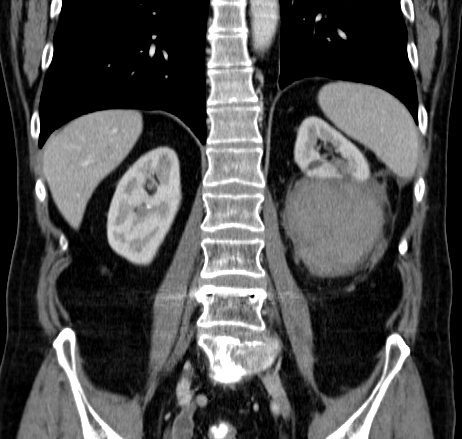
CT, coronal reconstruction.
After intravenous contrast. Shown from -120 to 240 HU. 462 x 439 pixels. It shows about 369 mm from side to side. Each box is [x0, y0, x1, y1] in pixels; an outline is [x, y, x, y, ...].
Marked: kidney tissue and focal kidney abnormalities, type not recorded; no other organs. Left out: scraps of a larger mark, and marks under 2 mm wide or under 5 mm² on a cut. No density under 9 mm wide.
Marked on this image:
Right kidney tissue: outline [161, 145, 168, 145, 174, 149, 179, 159, 180, 202, 170, 228, 158, 248, 155, 257, 149, 264, 140, 265, 129, 261, 112, 248, 107, 238, 108, 212, 111, 206, 113, 196, 117, 189, 117, 185, 126, 171, 141, 156]. Left kidney tissue: outline [309, 116, 318, 117, 327, 122, 351, 141, 364, 156, 368, 164, 369, 173, 375, 182, 355, 182, 349, 178, 351, 176, 349, 175, 351, 172, 350, 171, 338, 171, 338, 176, 335, 177, 327, 177, 321, 175, 313, 175, 309, 177, 304, 176, 295, 159, 295, 143, 301, 123, 305, 118].
Focal abnormality of the left kidney, 90 by 89 mm, outline [336, 171, 351, 171, 349, 173, 351, 176, 347, 178, 356, 182, 378, 182, 383, 184, 386, 191, 386, 203, 383, 207, 383, 236, 386, 246, 383, 251, 384, 253, 377, 261, 360, 261, 355, 266, 354, 270, 349, 272, 349, 274, 322, 276, 315, 274, 307, 267, 299, 257, 296, 256, 294, 243, 284, 230, 284, 210, 286, 206, 288, 193, 294, 189, 302, 177, 312, 175, 338, 176, 339, 175]; mean about 60 HU, lower than the kidney tissue beside it (about 105 HU).
The left kidney has a focal abnormality of 14 by 7 mm, medial part, at [306, 159, 324, 171].
The right kidney shows no marked focal abnormality here.